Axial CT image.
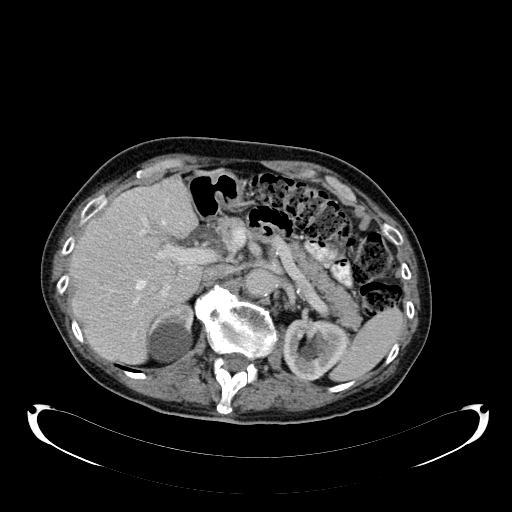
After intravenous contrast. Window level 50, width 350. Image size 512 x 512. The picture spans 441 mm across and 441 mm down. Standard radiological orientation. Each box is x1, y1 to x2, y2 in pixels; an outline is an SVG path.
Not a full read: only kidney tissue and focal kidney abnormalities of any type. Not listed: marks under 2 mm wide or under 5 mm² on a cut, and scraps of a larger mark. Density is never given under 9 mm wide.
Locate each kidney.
Right kidney tissue: outline M181 306H188L193 311V322L190 331L186 329L182 323L180 322H171L170 321H166L160 323L157 328L151 331L153 322L160 314L171 308H176Z, cut through its upper pole. Left kidney x1=281 y1=318 x2=350 y2=383.
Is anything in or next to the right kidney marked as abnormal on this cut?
Yes. Abnormality of the right kidney, posterior part, 4.0 x 3.4 cm, outline M165 321L183 323L191 333L192 342L189 351L184 356L170 362H158L152 357L146 349V341L147 336L152 333L159 323Z; attenuation near 10 HU, near water density, lower than the kidney tissue beside it (about 100 HU).
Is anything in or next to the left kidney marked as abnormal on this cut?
No. No focal abnormality is marked in the left kidney on this image.